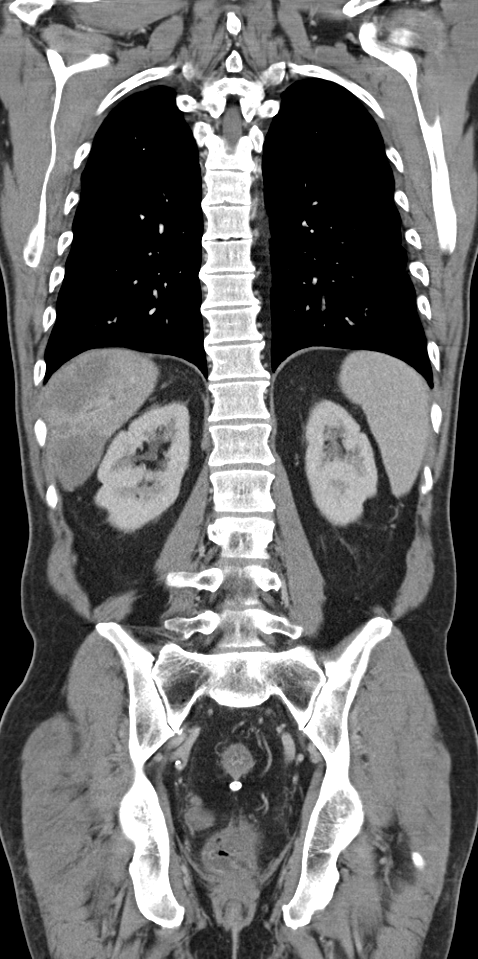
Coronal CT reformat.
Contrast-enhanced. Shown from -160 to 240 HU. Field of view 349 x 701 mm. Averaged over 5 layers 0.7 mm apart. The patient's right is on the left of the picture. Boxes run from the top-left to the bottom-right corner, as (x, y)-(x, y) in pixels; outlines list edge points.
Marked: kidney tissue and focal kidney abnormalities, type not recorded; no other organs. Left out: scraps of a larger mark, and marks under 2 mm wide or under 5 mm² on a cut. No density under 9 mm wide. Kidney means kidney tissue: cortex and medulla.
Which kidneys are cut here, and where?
The right renal parenchyma is at (94, 399)-(192, 533). The left renal parenchyma is at (303, 398)-(380, 528).
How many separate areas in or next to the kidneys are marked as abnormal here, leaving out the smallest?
None to list on this cut.
No focal lesion is recorded in the left kidney on this cut.